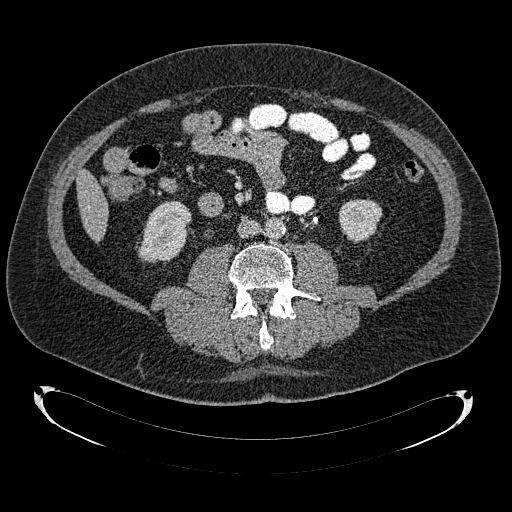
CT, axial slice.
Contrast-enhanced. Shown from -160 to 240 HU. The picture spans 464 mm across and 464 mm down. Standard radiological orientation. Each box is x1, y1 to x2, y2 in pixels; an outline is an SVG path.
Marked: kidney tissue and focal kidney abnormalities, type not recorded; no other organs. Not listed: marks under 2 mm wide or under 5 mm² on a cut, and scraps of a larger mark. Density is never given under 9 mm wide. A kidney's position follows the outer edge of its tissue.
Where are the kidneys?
Right kidney tissue: outline M168 202H180L189 211L191 215V222L185 229L187 232V238L178 255L167 261L148 263L142 260L138 252V248L143 241L144 229L153 211L160 205Z, cut through its lower pole. Left kidney tissue: outline M352 200H365L375 202L380 206L382 210L381 219L376 227L375 233L364 240L352 241L348 239L345 236L340 225V211L345 204Z.
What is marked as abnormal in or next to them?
No focal abnormality is recorded in either kidney on this cut.